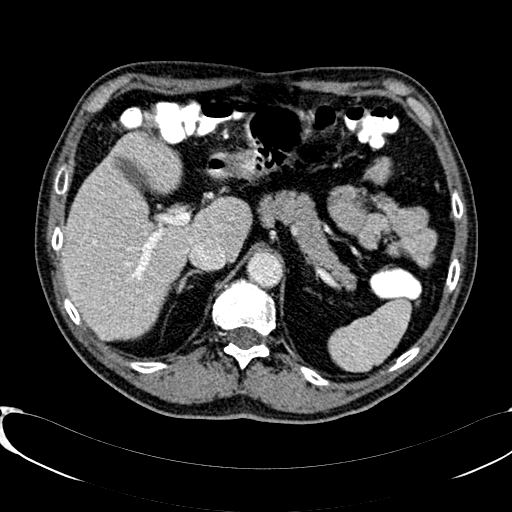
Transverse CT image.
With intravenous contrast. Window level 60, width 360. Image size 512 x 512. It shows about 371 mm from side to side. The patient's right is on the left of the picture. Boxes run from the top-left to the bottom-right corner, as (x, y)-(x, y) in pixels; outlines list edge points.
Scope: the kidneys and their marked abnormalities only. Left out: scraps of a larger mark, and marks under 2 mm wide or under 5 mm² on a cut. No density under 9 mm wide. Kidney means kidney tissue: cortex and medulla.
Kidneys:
No kidney is on this slice, which lies less than 3 cm above the level of the kidneys.